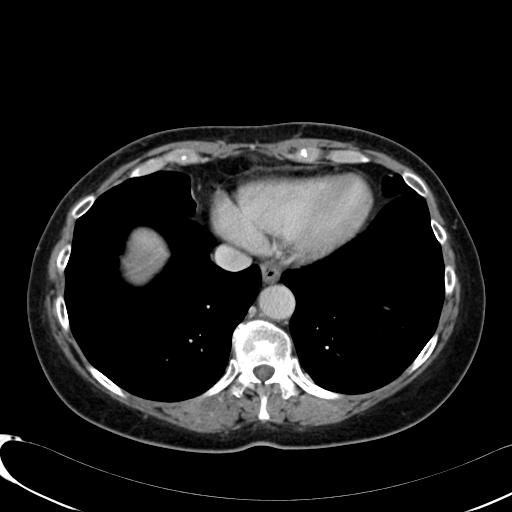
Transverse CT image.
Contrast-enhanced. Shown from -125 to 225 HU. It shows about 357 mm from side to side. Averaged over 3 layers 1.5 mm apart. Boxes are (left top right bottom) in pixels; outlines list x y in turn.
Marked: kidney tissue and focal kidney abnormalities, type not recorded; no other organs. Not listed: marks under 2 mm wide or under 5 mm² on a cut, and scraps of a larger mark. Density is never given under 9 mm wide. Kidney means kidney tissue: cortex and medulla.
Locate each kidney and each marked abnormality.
This slice is about 5 cm above the level of the kidneys and shows no kidney.